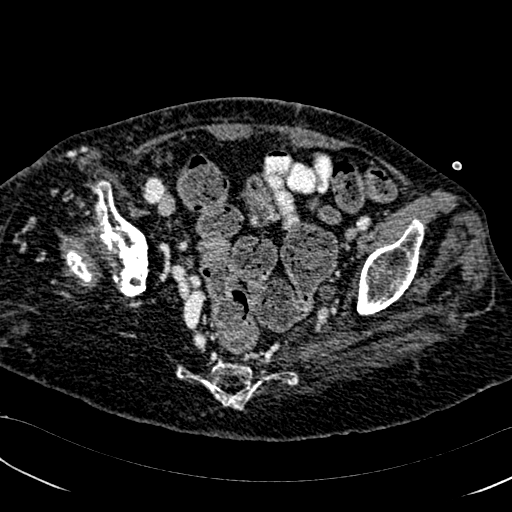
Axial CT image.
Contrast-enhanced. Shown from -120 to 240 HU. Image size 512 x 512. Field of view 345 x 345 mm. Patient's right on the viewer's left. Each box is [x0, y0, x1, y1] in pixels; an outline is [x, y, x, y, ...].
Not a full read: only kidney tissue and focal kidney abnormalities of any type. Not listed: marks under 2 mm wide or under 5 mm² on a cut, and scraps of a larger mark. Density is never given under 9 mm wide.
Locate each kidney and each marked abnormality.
This slice is about 14 cm below the level of the kidney and shows no kidney.